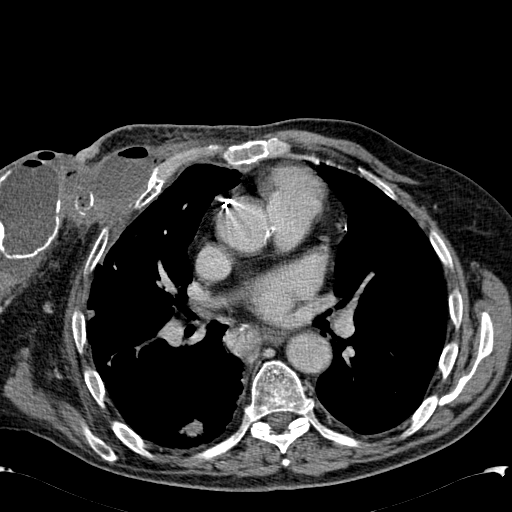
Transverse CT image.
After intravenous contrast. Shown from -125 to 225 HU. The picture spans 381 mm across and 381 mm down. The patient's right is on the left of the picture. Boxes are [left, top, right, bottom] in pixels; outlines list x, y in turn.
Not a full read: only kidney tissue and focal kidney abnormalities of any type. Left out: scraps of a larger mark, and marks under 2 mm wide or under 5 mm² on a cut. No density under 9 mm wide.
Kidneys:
The slice lies above the level of the kidneys, by about 13 cm; no kidney tissue is cut.